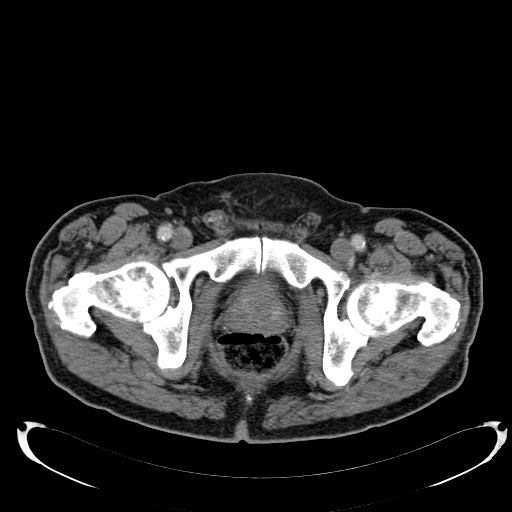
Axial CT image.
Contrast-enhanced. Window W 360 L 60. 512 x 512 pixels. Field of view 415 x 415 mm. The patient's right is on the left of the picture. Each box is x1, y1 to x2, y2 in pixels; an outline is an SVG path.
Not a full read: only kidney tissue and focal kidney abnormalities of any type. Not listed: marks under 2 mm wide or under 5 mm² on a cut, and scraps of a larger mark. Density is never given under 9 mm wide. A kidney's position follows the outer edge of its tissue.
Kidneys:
The slice lies below the level of the kidneys, by roughly 18 cm; no kidney tissue is cut.